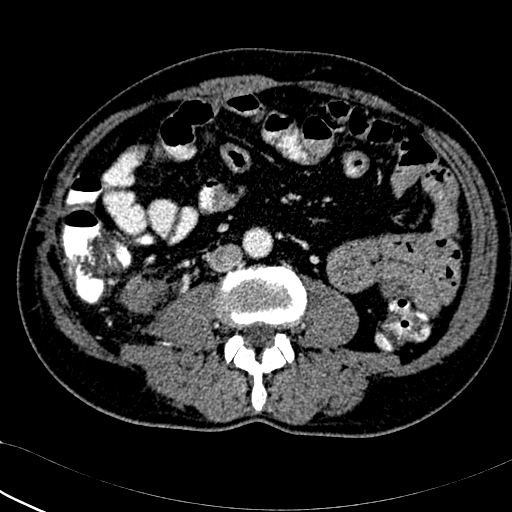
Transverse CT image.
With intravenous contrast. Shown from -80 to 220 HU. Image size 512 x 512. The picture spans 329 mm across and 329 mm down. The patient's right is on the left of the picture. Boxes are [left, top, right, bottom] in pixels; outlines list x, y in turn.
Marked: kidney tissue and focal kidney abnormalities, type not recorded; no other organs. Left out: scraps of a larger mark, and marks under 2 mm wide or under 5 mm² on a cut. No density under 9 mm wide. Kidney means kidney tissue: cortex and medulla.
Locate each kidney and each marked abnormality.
On the right, this cut meets only the lesion; it joins the kidney tissue on other slices. No left kidney on this image.
26 mm lesion of the right kidney, outline [134, 280, 140, 280, 143, 283, 153, 284, 158, 288, 156, 296, 157, 304, 155, 307, 151, 308, 152, 308, 151, 311, 145, 312, 142, 314, 130, 312, 130, 310, 120, 301, 119, 293, 123, 290, 125, 285]; average density 50 HU.